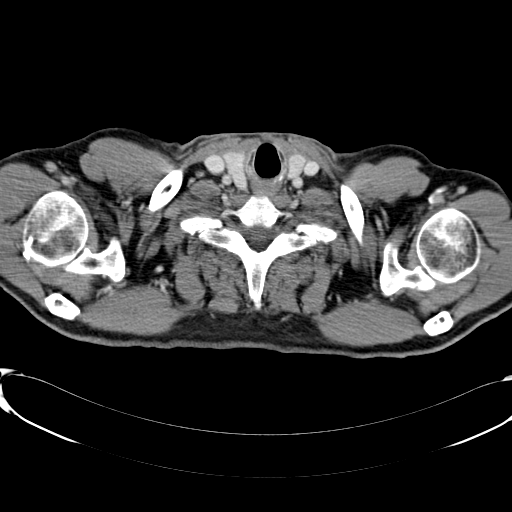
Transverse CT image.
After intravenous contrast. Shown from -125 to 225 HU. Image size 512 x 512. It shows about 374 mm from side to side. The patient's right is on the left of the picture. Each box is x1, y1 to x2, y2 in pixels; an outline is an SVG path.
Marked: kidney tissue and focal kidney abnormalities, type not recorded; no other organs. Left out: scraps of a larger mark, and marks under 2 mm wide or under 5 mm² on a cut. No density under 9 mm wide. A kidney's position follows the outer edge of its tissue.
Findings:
The slice lies above the level of the kidneys, by roughly 27 cm; no kidney tissue is cut.